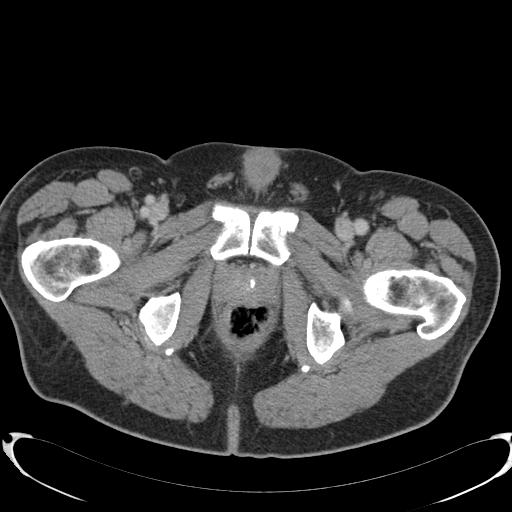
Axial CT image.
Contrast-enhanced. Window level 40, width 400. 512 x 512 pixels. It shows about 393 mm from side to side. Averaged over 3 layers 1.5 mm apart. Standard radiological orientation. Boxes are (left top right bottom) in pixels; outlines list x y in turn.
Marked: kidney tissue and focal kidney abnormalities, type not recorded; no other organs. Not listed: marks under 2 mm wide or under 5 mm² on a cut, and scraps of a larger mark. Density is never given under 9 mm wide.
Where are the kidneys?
This slice is about 20 cm below the level of the kidneys and shows no kidney.
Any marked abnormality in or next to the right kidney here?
No.
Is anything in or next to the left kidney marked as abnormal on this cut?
No.